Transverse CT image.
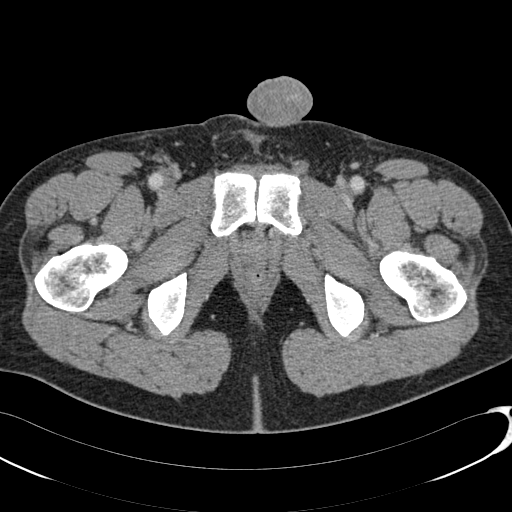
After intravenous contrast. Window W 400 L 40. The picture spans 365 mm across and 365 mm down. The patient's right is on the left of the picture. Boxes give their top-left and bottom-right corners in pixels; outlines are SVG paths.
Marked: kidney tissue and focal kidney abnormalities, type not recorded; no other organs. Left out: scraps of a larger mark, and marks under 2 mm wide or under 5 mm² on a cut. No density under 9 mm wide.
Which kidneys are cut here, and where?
The slice lies below the level of the kidneys, by roughly 23 cm; no kidney tissue is cut.
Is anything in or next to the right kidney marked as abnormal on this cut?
No.
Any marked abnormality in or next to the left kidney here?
No.